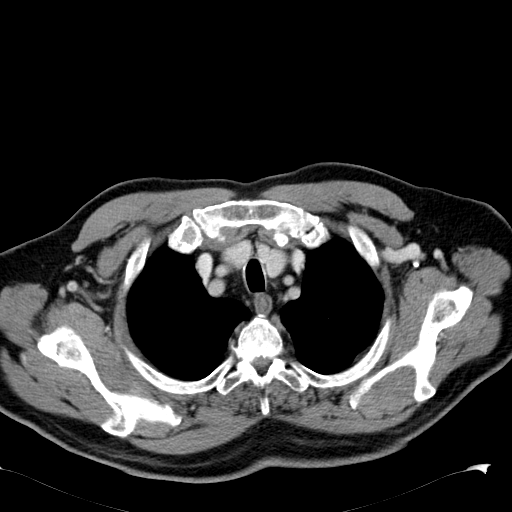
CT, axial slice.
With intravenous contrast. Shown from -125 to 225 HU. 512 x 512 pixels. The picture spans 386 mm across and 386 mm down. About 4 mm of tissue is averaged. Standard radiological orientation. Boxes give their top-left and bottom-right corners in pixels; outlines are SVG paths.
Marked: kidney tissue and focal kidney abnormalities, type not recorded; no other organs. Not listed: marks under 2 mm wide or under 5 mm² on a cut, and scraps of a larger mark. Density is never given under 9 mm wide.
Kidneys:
No kidney is on this slice, which lies about 28 cm above the level of the kidney.